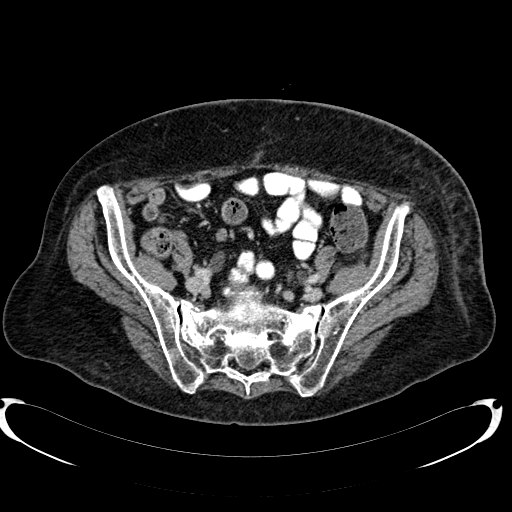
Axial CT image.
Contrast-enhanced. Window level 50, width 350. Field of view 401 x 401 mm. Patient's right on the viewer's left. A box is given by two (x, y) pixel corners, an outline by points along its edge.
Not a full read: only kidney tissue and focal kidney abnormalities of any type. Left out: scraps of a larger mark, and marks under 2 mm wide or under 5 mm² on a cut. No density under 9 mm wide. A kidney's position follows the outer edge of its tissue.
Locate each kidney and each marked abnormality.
No kidney is on this slice, which lies about 6 cm below the level of the kidneys.